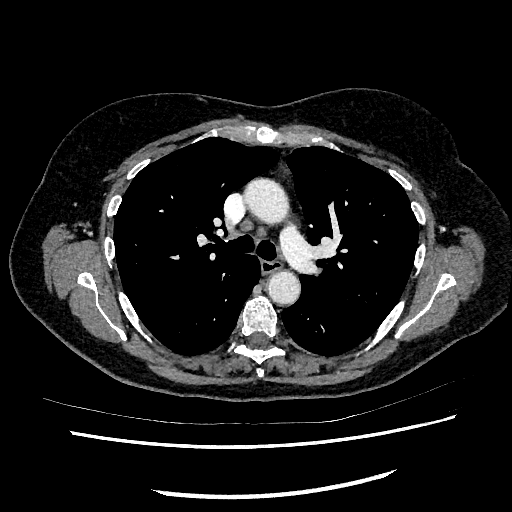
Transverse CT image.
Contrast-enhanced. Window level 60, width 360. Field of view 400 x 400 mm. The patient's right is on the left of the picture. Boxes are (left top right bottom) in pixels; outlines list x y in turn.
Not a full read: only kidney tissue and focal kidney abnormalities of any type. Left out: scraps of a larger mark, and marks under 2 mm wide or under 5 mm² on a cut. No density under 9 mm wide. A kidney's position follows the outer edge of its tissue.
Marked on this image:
This slice is roughly 15 cm above the level of the kidneys and shows no kidney.